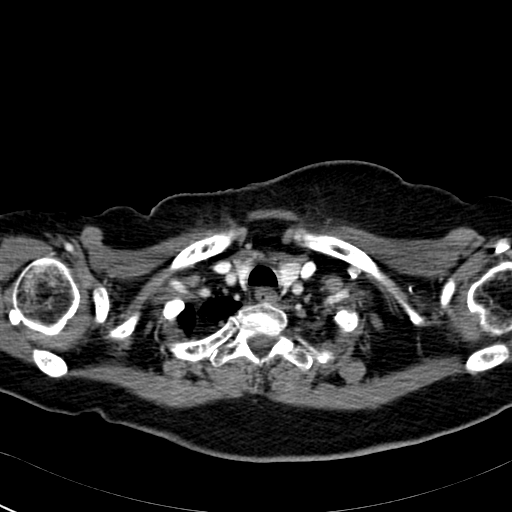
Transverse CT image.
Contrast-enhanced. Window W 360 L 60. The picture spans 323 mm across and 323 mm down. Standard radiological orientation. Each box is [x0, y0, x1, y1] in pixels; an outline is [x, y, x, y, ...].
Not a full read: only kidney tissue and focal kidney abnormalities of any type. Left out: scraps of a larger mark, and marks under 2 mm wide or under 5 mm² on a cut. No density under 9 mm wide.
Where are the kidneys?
This slice is roughly 25 cm above the level of the kidneys and shows no kidney.
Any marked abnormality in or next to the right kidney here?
No.
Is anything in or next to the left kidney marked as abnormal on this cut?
No.